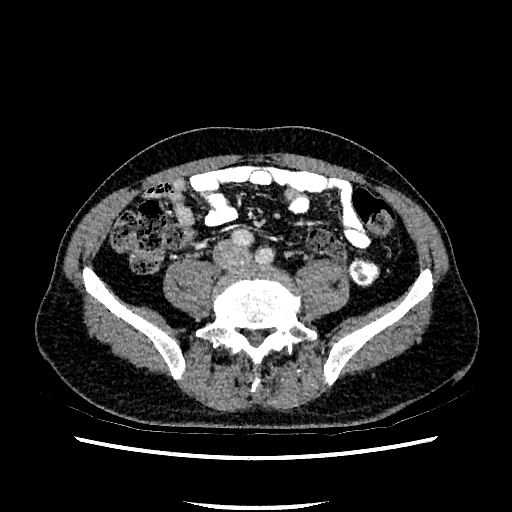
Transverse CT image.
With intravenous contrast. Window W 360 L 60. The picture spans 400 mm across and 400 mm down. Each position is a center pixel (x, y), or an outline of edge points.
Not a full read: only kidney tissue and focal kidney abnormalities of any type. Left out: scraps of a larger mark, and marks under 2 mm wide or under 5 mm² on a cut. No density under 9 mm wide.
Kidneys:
The slice lies below the level of the kidneys, by roughly 6 cm; no kidney tissue is cut.